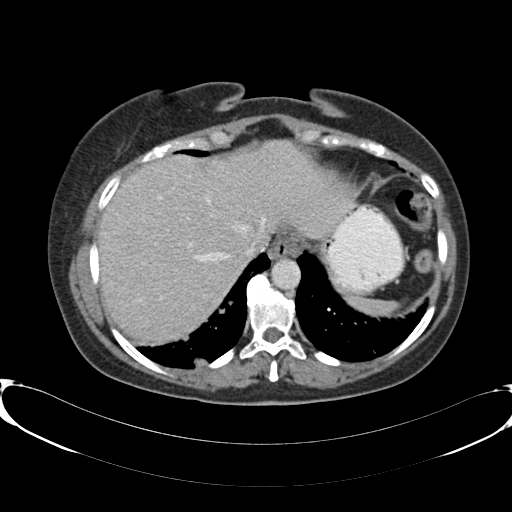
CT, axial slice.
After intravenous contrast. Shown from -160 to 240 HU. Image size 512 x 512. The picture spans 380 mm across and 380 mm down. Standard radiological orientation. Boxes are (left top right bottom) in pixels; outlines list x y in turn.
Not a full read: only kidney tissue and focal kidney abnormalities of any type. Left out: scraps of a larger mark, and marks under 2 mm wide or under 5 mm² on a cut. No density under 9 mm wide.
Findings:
This slice is roughly 3 cm above the level of the kidneys and shows no kidney.